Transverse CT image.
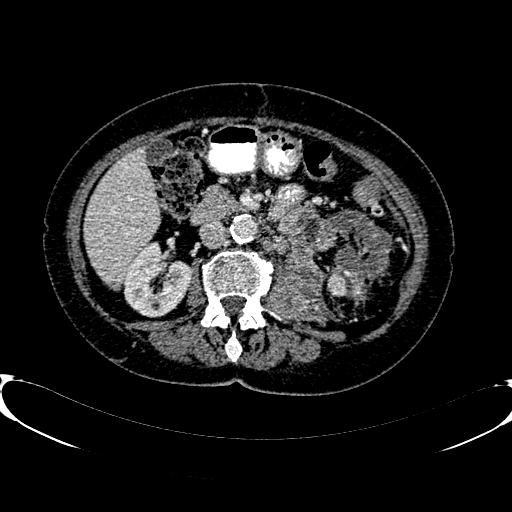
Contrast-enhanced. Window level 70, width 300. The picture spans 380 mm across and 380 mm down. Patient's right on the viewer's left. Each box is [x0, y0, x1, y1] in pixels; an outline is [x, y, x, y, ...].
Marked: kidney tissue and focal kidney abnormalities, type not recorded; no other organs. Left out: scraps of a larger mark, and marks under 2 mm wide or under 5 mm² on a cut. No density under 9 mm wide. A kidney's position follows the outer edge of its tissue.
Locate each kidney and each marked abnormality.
Right kidney tissue: outline [152, 243, 158, 243, 160, 247, 160, 263, 158, 266, 158, 275, 152, 280, 151, 283, 152, 289, 154, 290, 155, 294, 158, 294, 162, 291, 164, 283, 167, 279, 168, 272, 170, 271, 171, 265, 176, 261, 182, 261, 190, 268, 191, 271, 191, 279, 185, 296, 179, 301, 175, 309, 169, 311, 163, 317, 146, 317, 145, 315, 140, 314, 138, 311, 132, 309, 132, 307, 125, 299, 124, 292, 125, 274, 127, 273, 128, 268, 131, 266, 132, 261, 147, 245]. The left kidney is absent.
- The right kidney has a focal abnormality of 0.7 x 0.6 cm, posterior part, at [151, 299, 161, 311].